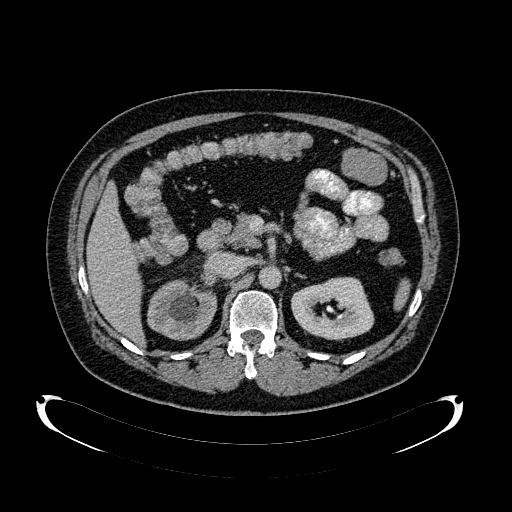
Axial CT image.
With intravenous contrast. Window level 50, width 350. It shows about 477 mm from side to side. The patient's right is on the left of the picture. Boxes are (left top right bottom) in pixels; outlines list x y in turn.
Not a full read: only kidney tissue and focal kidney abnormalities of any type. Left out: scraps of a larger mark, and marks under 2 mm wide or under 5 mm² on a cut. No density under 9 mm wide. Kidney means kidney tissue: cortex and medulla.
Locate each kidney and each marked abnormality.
Right kidney (146 278 219 342). Left kidney tissue: (289 276 375 341).
Lesion of the right kidney, at (200 271 217 287); seen only at its margin on this cut.
The left kidney shows no marked lesion here.